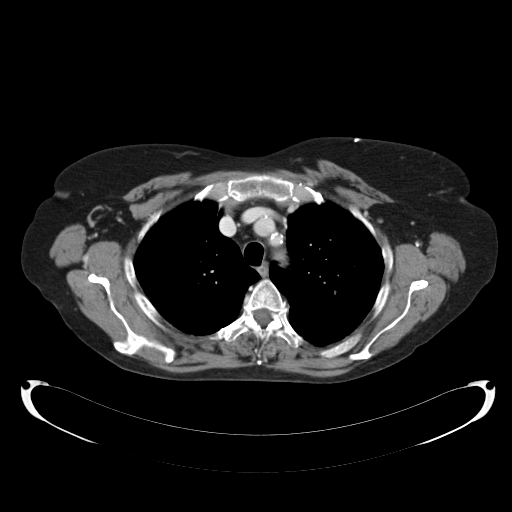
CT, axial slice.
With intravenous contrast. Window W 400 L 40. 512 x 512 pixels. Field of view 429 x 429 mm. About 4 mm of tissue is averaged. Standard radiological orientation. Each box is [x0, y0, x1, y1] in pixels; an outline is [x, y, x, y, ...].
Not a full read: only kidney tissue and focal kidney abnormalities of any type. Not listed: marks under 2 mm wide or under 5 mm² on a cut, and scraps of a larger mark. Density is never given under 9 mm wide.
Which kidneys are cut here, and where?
The slice lies above the level of the kidney, by roughly 19 cm; no kidney tissue is cut.
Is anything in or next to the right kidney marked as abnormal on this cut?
No.
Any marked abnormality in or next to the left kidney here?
No.